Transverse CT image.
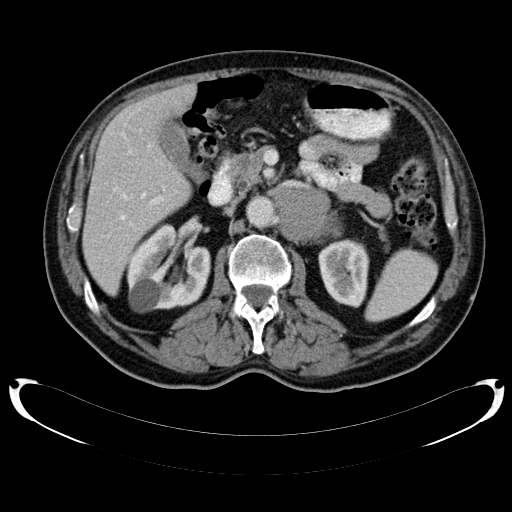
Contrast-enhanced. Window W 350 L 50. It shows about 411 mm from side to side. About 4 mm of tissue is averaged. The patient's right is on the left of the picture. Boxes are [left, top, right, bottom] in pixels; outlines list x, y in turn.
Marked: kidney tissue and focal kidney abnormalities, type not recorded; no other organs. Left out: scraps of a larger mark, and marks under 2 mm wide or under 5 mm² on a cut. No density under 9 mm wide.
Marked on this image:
Right kidney tissue: outline [163, 225, 172, 226, 175, 231, 174, 246, 161, 260, 162, 264, 169, 265, 164, 278, 164, 279, 167, 282, 176, 282, 186, 277, 186, 260, 191, 248, 206, 248, 209, 252, 210, 265, 205, 286, 200, 297, 197, 300, 183, 306, 173, 307, 172, 309, 154, 309, 162, 294, 162, 288, 160, 285, 150, 279, 144, 278, 138, 281, 131, 290, 128, 288, 128, 273, 129, 265, 135, 251, 142, 242, 146, 240, 160, 226]. The left renal parenchyma is at [317, 239, 371, 309], cut through its upper pole.
The right kidney has a focal lesion of 3.0 x 2.5 cm, posterolateral part, at [128, 277, 163, 314]; mean about 10 HU, close to water in density.
No focal lesion is recorded in the left kidney on this cut.